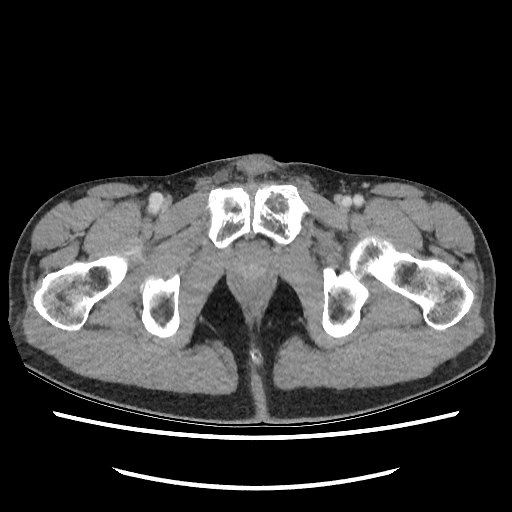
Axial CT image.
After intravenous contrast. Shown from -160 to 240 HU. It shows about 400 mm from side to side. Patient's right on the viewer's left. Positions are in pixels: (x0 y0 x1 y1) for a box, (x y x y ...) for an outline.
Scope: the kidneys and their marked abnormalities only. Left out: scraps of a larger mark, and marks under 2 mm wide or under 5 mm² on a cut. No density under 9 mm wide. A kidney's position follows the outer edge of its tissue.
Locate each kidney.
The slice lies below the level of the kidneys, by roughly 22 cm; no kidney tissue is cut.
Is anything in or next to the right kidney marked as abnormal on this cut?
No.
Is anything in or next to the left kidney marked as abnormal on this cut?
No.